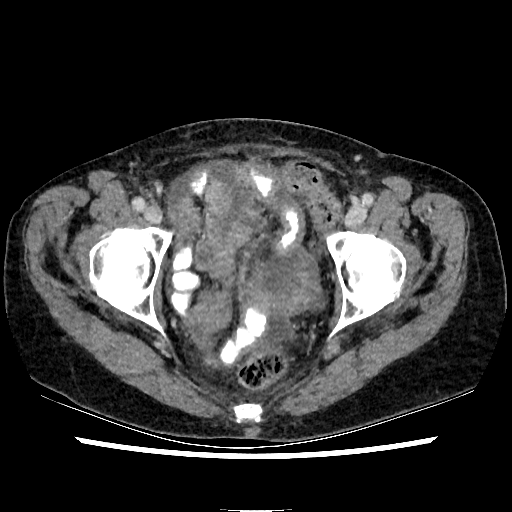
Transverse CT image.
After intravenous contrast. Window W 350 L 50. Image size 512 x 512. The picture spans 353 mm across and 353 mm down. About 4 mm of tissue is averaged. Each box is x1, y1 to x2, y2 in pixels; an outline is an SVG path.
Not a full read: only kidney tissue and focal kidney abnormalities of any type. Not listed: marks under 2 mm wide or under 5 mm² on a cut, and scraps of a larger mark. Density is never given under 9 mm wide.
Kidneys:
This slice is roughly 14 cm below the level of the kidneys and shows no kidney.